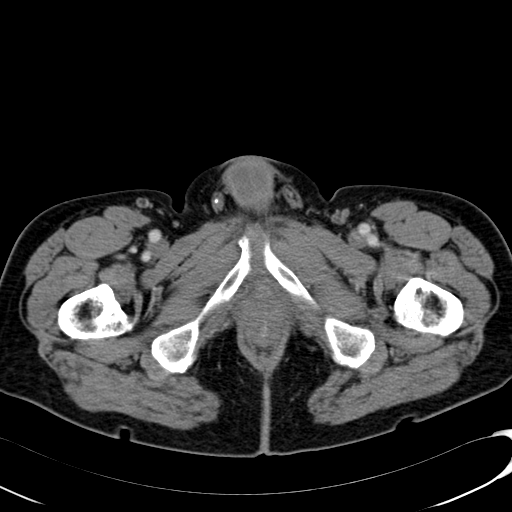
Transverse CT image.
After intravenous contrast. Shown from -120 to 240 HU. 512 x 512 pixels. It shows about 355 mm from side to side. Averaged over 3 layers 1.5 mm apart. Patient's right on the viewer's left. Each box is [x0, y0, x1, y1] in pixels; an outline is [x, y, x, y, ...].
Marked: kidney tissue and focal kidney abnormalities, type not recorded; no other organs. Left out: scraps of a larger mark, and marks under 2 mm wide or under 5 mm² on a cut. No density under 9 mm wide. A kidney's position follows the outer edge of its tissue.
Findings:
No kidney is on this slice, which lies about 21 cm below the level of the kidneys.